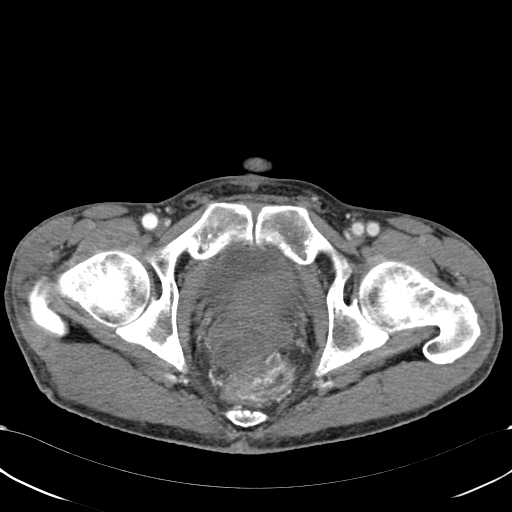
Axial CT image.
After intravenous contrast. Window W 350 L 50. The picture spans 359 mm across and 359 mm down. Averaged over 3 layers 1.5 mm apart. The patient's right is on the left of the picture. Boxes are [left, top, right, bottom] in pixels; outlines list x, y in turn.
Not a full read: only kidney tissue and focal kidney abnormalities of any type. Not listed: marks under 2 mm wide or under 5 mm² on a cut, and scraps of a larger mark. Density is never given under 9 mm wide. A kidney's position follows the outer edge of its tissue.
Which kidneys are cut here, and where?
No kidney is on this slice, which lies about 16 cm below the level of the kidney.
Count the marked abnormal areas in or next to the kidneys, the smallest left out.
None.